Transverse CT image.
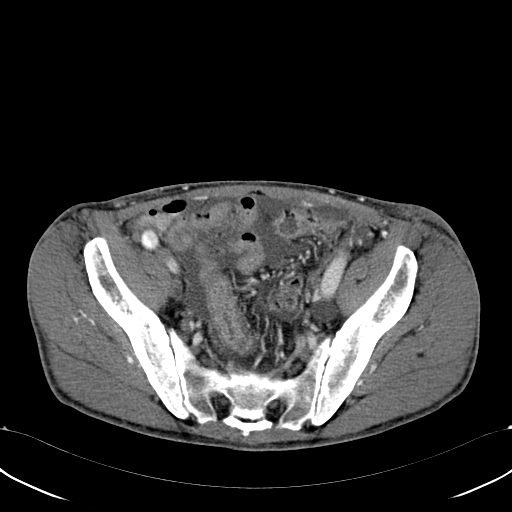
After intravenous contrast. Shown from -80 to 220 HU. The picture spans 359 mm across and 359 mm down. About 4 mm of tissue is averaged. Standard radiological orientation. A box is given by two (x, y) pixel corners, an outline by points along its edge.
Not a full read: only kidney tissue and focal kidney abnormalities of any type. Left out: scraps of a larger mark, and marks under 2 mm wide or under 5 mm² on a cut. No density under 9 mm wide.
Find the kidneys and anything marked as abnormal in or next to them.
This slice is about 9 cm below the level of the kidney and shows no kidney.